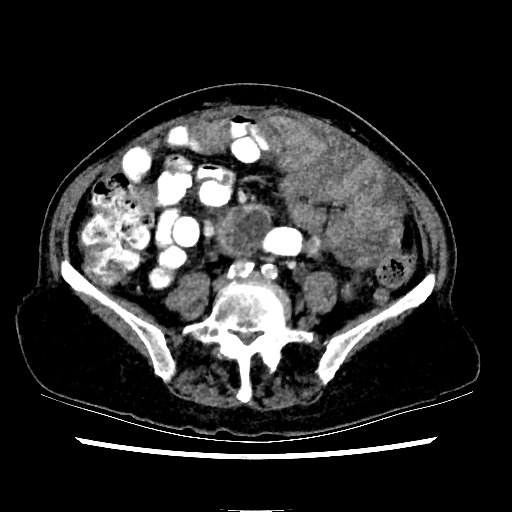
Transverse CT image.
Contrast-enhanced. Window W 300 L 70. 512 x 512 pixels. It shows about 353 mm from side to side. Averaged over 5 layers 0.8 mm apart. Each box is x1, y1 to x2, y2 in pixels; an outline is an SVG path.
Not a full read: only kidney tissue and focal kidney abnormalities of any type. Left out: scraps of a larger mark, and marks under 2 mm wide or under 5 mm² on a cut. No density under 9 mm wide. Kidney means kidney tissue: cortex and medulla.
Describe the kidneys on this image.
No kidney is on this slice, which lies about 3 cm below the level of the kidneys.